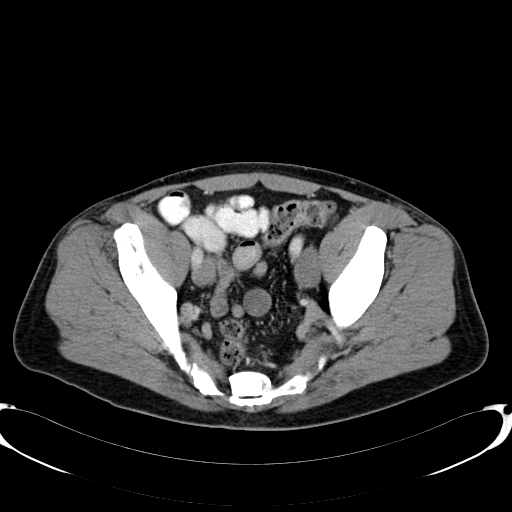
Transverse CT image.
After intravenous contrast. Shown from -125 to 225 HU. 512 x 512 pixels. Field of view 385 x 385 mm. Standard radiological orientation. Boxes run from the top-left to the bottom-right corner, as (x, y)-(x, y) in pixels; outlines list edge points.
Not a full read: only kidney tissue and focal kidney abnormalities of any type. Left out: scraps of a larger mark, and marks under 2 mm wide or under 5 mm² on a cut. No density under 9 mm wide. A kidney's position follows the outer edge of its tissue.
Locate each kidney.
No kidney is on this slice, which lies roughly 11 cm below the level of the kidneys.
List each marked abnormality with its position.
None.